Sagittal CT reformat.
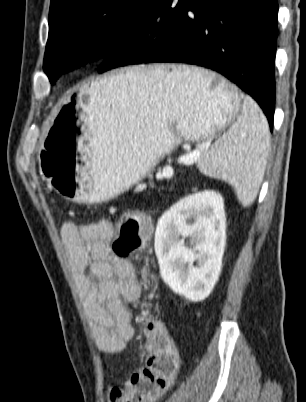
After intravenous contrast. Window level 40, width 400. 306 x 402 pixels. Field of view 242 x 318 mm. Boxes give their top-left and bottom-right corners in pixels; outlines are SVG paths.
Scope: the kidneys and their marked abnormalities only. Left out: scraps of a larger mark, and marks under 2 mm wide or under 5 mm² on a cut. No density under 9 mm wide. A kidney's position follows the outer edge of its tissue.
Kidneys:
The left renal parenchyma is at x1=152 y1=190 x2=229 y2=304.
Left renal abnormality, at x1=177 y1=234 x2=184 y2=240; seen only at its margin on this cut. The left kidney has an abnormality of 0.8 x 0.7 cm, at x1=185 y1=215 x2=195 y2=227.
Impression: two marked abnormalities on this image.